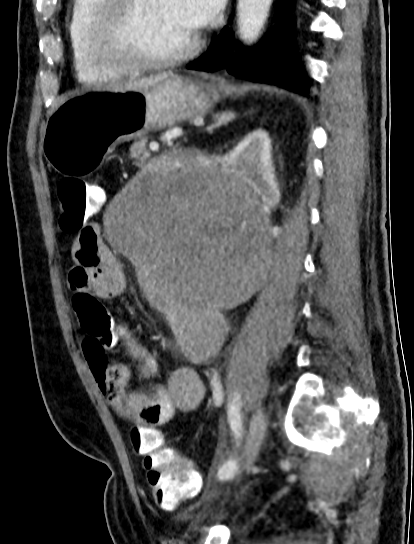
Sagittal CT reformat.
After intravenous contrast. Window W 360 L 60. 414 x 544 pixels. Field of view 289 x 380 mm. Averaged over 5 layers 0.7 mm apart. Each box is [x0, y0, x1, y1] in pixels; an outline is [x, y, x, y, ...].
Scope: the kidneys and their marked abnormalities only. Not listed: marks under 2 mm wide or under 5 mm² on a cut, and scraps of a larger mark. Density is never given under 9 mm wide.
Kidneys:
Left kidney tissue: outline [256, 130, 267, 132, 271, 139, 272, 167, 279, 184, 277, 204, 270, 204, 270, 199, 262, 197, 260, 194, 255, 193, 257, 186, 248, 179, 242, 179, 238, 175, 228, 173, 225, 170, 217, 167, 209, 166, 206, 163, 202, 162, 201, 159, 204, 156, 217, 157, 228, 154, 248, 133].
Lesion of the left kidney, 14.8 x 12.0 cm, outline [182, 149, 189, 149, 202, 155, 202, 161, 211, 166, 219, 167, 232, 174, 240, 175, 243, 179, 249, 179, 257, 184, 258, 187, 255, 191, 257, 193, 261, 194, 264, 197, 271, 198, 272, 199, 270, 202, 272, 204, 275, 204, 272, 212, 273, 215, 270, 218, 274, 222, 274, 245, 273, 260, 269, 278, 266, 284, 243, 304, 239, 305, 236, 308, 232, 308, 221, 312, 225, 316, 227, 331, 220, 347, 211, 357, 205, 361, 192, 361, 187, 358, 177, 343, 177, 339, 172, 328, 172, 325, 169, 321, 169, 318, 165, 313, 151, 305, 145, 298, 140, 287, 136, 271, 129, 264, 129, 261, 123, 255, 116, 252, 106, 241, 104, 231, 104, 216, 106, 214, 107, 207, 122, 191, 122, 189, 127, 185, 136, 173, 144, 165, 154, 159, 166, 153]; attenuation near 55 HU, similar to the adjacent parenchyma (70 HU).